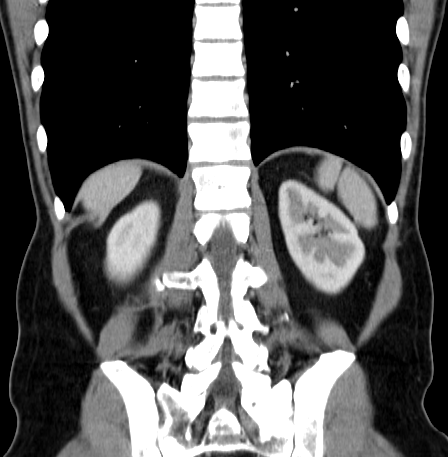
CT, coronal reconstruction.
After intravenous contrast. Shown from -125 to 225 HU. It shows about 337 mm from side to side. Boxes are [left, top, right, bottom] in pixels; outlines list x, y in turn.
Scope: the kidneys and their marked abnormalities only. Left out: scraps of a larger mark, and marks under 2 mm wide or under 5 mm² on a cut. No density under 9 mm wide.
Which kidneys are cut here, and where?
Right kidney tissue: [104, 199, 162, 282]. The left renal parenchyma is at [277, 176, 367, 297].
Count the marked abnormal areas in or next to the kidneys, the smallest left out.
None.
No focal abnormality is recorded in either kidney on this cut.